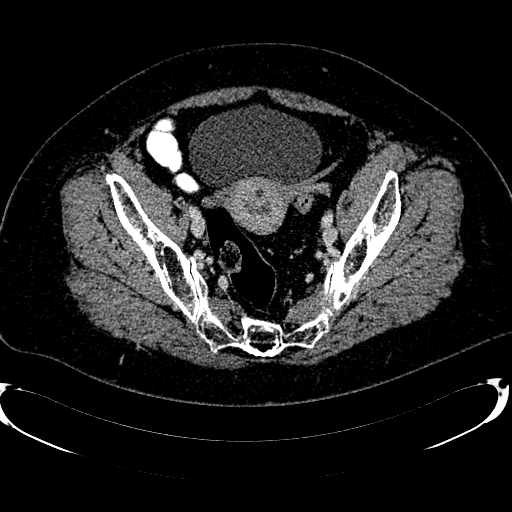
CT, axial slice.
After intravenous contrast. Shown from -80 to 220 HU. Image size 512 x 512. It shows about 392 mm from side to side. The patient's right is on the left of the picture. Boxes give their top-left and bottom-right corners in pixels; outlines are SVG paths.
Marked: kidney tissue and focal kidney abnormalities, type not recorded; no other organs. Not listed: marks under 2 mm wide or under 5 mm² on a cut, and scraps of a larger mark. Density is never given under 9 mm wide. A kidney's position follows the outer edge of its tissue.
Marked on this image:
This slice is about 11 cm below the level of the kidneys and shows no kidney.